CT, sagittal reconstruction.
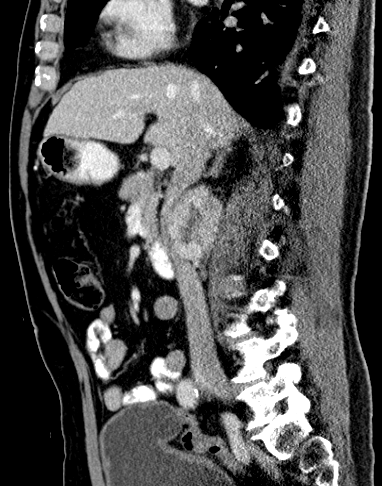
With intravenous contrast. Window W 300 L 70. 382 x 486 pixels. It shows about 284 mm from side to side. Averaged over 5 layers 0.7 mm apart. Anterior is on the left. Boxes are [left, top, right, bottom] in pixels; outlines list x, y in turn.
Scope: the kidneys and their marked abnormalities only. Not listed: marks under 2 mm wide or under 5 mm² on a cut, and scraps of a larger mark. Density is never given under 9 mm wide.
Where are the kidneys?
The right renal parenchyma is at [166, 184, 223, 265]; the outlined structure lies near the midline and may not be kidney.
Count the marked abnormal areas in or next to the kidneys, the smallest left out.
None.
The right kidney shows no marked abnormality here.